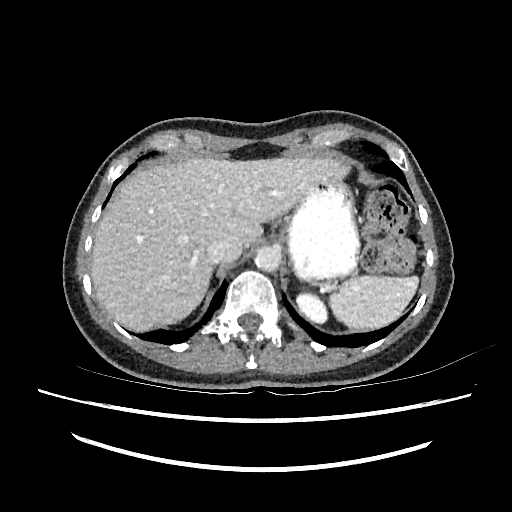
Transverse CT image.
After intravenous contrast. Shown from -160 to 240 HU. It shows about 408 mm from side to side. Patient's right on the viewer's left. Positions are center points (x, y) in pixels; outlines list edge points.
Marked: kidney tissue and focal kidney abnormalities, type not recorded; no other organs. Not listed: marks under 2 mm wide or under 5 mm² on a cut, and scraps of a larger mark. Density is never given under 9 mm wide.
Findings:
The right kidney is not seen on this cut. Left kidney tissue: outline (304, 294) (317, 295) (322, 300) (328, 312) (327, 319) (325, 321) (314, 320) (304, 313) (299, 305) (299, 297), cut through its upper pole.
No lesion is recorded in the left kidney on this cut.